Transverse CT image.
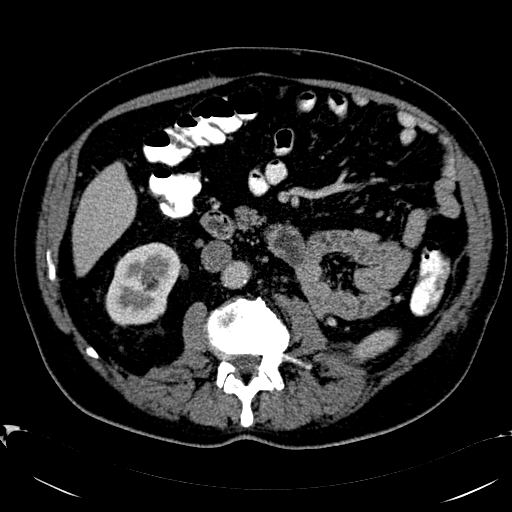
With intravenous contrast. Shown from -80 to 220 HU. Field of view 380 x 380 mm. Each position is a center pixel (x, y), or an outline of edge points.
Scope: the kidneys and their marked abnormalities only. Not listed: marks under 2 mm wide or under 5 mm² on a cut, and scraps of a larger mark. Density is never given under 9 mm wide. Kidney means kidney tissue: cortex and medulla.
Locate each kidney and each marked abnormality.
Right kidney tissue: outline (151, 243) (164, 244) (177, 253) (179, 257) (179, 262) (181, 263) (181, 271) (179, 272) (178, 278) (175, 281) (174, 286) (168, 293) (166, 310) (158, 319) (152, 322) (141, 323) (140, 325) (120, 325) (110, 317) (109, 312) (106, 309) (106, 295) (108, 294) (110, 284) (112, 283) (113, 278) (115, 277) (116, 265) (128, 252) (132, 251) (133, 249) (142, 247) (143, 245), cut through its lower pole. The left renal fossa holds no kidney.
No focal abnormality is marked in the right kidney on this image.